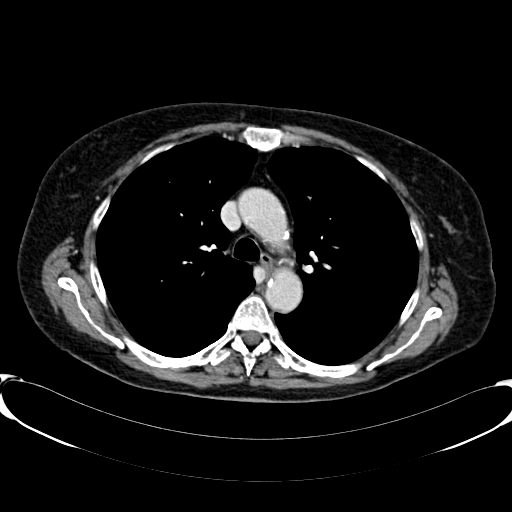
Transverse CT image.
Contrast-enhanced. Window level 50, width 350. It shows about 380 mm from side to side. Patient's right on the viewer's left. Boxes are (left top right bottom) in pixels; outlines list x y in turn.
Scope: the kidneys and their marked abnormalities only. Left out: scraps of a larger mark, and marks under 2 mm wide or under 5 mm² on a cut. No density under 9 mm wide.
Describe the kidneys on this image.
No kidney is on this slice, which lies roughly 21 cm above the level of the kidney.